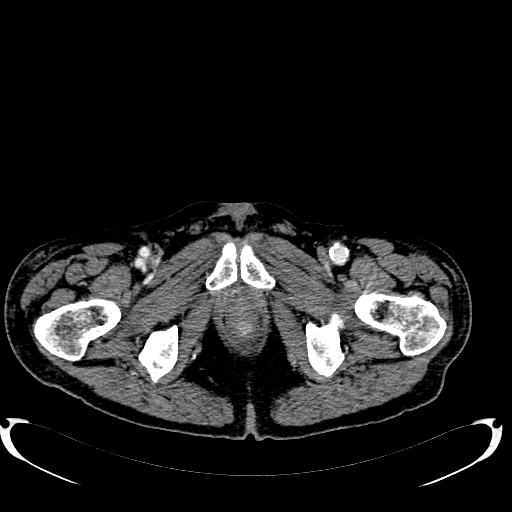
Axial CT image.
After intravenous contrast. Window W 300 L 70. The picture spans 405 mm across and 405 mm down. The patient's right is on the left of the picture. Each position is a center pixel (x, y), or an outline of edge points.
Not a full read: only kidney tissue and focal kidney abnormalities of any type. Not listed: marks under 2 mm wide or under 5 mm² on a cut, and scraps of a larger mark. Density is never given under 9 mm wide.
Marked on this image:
The slice lies below the level of the kidney, by roughly 18 cm; no kidney tissue is cut.